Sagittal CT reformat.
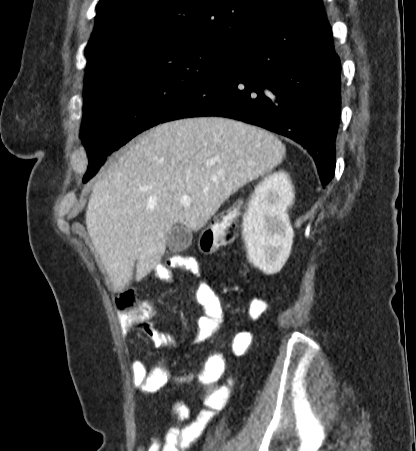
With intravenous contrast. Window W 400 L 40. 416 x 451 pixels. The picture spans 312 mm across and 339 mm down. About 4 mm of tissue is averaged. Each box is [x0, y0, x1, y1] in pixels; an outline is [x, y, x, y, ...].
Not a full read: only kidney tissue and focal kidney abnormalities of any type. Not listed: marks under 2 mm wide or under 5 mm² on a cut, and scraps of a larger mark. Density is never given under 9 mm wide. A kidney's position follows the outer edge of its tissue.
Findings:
Right kidney [240, 171, 296, 276].
No focal abnormality is marked in the right kidney on this image.